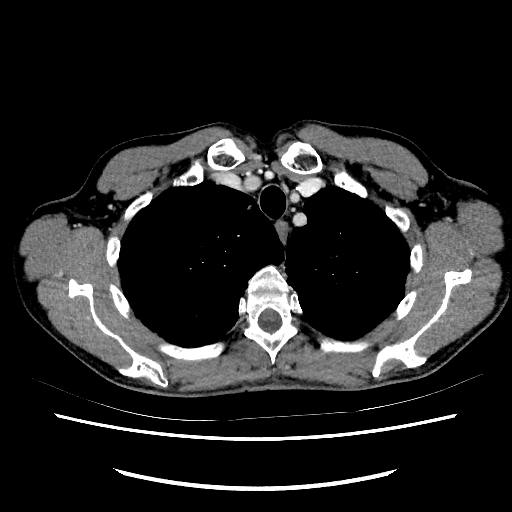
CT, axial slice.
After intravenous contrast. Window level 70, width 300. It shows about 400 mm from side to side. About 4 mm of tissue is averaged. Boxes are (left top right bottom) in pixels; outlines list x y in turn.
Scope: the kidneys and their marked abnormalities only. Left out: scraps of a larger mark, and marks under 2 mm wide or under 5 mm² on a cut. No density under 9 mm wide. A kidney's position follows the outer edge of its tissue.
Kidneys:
This slice is roughly 23 cm above the level of the kidneys and shows no kidney.